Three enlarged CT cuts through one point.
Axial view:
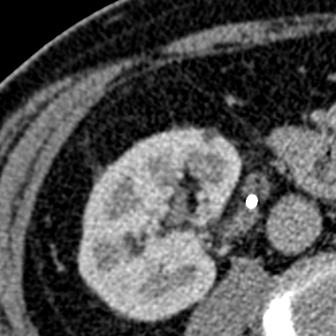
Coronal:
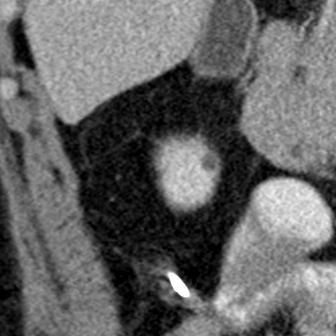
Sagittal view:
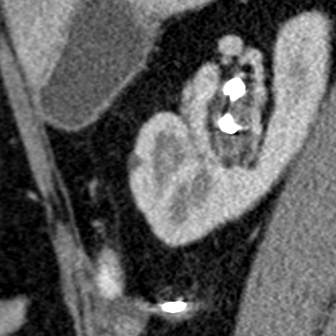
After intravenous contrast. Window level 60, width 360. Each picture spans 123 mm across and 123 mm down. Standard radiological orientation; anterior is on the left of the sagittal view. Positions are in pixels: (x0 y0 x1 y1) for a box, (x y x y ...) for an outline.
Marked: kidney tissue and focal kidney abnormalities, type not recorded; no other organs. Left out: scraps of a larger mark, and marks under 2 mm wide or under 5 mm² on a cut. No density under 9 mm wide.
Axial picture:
Right kidney (76 124 244 325).
The right kidney has a focal abnormality of 7 by 5 mm, anteromedial part, at (200 125 221 145).
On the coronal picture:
Right kidney (157 138 220 211).
- 6 by 6 mm focal abnormality of the right kidney, medial part, at (200 152 220 173).
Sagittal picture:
Right kidney (127 8 334 252).
- Focal abnormality of the right kidney, anterior part, 6 by 6 mm, at (125 152 144 173).
The focal abnormality at (200 125 221 145) (axial), (200 152 220 173) (coronal) and (125 152 144 173) (sagittal) is one and the same: right kidney, anteromedial lower third, 6 mm wide, 6 mm deep and 6 mm tall on these cuts.